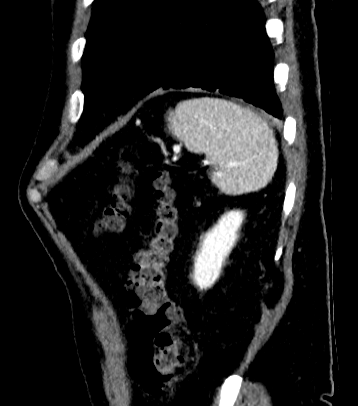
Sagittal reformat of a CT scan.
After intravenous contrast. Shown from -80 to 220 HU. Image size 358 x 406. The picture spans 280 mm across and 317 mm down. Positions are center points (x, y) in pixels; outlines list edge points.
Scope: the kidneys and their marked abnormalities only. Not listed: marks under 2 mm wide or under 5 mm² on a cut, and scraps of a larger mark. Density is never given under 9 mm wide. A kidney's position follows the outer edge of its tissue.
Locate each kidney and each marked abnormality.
Left kidney tissue: outline (230, 211) (241, 211) (244, 216) (238, 233) (237, 240) (226, 259) (221, 274) (217, 281) (211, 287) (200, 289) (196, 286) (193, 279) (195, 255) (200, 247) (200, 243) (204, 235) (217, 223) (223, 215).
The left kidney shows no marked focal abnormality here.